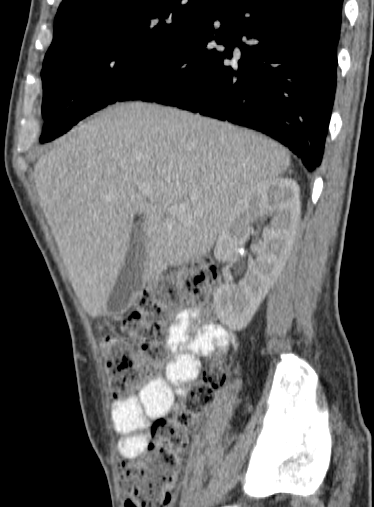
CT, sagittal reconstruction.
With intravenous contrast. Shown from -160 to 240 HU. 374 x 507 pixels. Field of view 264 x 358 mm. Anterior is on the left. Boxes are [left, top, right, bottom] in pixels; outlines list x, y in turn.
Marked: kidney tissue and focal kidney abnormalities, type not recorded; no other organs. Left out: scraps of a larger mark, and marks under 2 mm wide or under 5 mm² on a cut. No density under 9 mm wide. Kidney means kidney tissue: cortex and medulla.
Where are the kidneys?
Right kidney tissue: [212, 174, 303, 333].
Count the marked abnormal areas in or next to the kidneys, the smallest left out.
None.
No focal lesion is recorded in the right kidney on this cut.